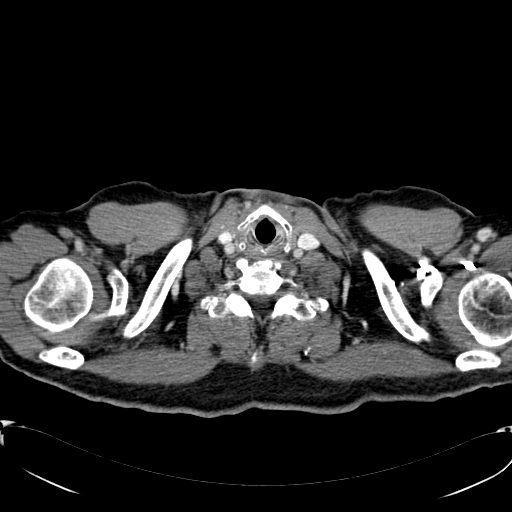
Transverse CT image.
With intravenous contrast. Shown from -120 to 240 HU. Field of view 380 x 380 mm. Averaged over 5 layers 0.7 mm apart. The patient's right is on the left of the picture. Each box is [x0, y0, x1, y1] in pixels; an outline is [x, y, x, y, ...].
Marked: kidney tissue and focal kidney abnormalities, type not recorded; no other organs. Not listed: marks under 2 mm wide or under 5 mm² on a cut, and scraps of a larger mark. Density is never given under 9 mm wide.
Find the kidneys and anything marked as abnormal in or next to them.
The slice lies above the level of the kidney, by about 28 cm; no kidney tissue is cut.